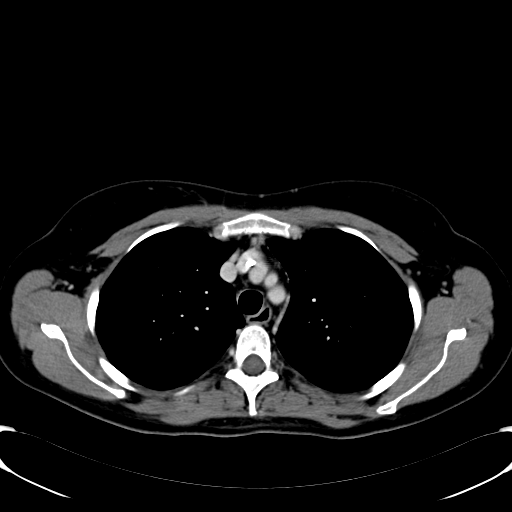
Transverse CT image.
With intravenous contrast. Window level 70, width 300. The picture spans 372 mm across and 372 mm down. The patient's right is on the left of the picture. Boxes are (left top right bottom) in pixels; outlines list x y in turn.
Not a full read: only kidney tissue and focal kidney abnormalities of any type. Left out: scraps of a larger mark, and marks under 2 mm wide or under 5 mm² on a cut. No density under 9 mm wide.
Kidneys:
The slice lies above the level of the kidneys, by roughly 16 cm; no kidney tissue is cut.